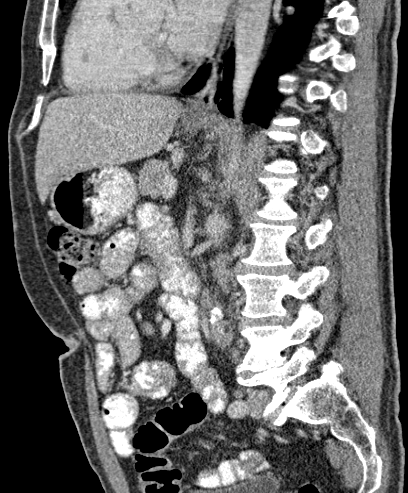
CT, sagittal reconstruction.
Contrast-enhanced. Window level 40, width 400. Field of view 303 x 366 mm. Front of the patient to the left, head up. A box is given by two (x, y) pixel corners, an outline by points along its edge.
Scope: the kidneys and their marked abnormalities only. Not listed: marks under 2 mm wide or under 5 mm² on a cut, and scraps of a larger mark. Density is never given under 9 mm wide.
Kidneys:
The left renal parenchyma is at (205, 214)-(230, 239).
No abnormality is recorded in the left kidney on this cut.